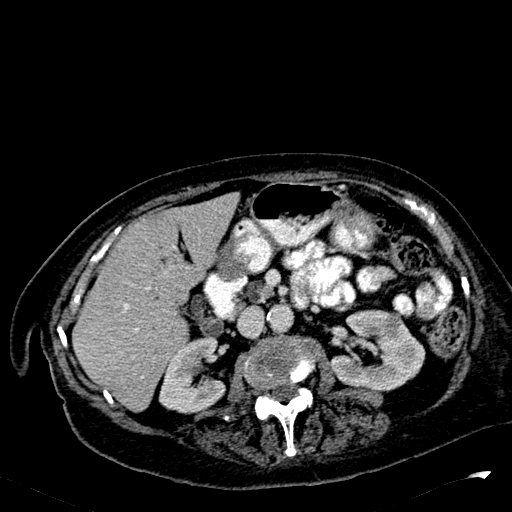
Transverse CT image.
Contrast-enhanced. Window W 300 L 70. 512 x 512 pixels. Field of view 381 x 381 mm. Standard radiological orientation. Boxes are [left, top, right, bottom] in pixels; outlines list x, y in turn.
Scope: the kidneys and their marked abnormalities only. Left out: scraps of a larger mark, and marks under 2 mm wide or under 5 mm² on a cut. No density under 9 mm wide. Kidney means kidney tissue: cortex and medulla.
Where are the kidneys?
Right kidney tissue: [158, 335, 228, 416]; the slice crosses its middle third. Left kidney tissue: [330, 308, 427, 393], cut through its middle third.
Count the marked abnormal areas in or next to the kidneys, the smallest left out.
One.
- The left kidney has a lesion of 9 x 6 mm, anterior part, at [388, 312, 402, 322].
No focal abnormality is marked in the right kidney on this image.